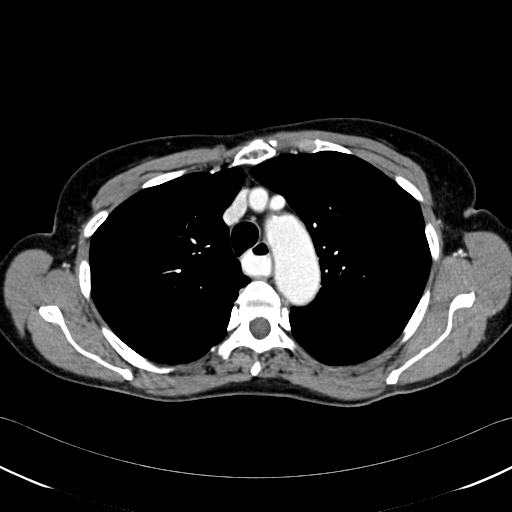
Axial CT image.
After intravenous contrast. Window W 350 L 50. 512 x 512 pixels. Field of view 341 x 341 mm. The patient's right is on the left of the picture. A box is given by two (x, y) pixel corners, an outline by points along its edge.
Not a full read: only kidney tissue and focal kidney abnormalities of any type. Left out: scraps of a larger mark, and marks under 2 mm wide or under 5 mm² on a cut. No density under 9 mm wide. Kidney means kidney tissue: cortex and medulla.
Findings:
This slice is about 16 cm above the level of the kidneys and shows no kidney.